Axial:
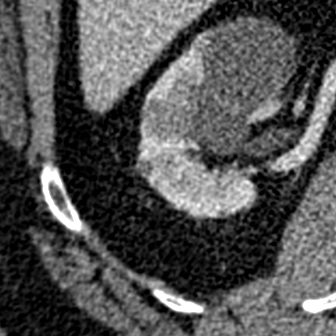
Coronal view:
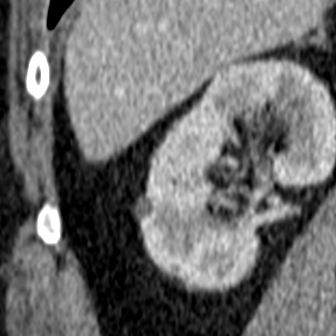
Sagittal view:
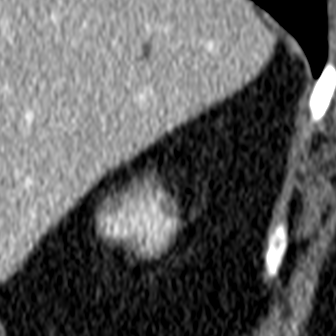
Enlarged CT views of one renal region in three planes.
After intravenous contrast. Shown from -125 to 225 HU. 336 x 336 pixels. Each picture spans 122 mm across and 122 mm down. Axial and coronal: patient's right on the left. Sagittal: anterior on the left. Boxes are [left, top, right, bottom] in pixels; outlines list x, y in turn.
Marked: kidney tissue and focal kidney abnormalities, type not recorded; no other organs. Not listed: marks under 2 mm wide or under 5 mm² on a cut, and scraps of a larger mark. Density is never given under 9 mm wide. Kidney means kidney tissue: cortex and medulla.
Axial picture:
Right kidney tissue: outline [206, 31, 206, 37, 201, 46, 201, 83, 196, 86, 191, 93, 191, 110, 193, 112, 193, 117, 191, 119, 191, 136, 193, 141, 184, 148, 184, 155, 190, 159, 199, 159, 205, 167, 211, 170, 238, 170, 242, 176, 246, 176, 251, 181, 251, 185, 255, 187, 255, 201, 247, 210, 239, 211, 237, 215, 228, 216, 222, 208, 219, 210, 216, 217, 193, 217, 189, 215, 187, 211, 174, 206, 172, 202, 163, 197, 163, 193, 158, 187, 160, 182, 157, 179, 150, 182, 146, 177, 154, 170, 152, 163, 146, 159, 137, 160, 137, 155, 141, 147, 141, 117, 143, 115, 143, 102, 146, 101, 150, 95, 150, 90, 154, 86, 154, 82, 169, 69, 169, 65, 176, 60, 180, 54, 186, 52, 189, 43, 197, 35, 197, 33], cut through its interpolar region.
The right kidney has a focal lesion of 0.7 x 0.6 cm, posterolateral part, at [133, 157, 156, 178].
Right renal focal lesion, at [150, 177, 162, 191]; smaller than 5 mm in this plane.
Focal lesion of the right kidney, anteromedial part, 5.2 x 3.4 cm, outline [238, 17, 255, 17, 279, 26, 285, 32, 292, 48, 292, 68, 279, 96, 262, 111, 249, 117, 251, 132, 242, 146, 238, 150, 231, 152, 210, 152, 198, 146, 191, 137, 191, 118, 193, 116, 193, 113, 191, 111, 191, 92, 193, 88, 201, 82, 201, 45, 206, 34, 220, 23, 230, 19, 236, 19]; mean about 10 HU, near water density.
Focal lesion of the right kidney, at [215, 206, 229, 221]; under 5 mm on this cut.
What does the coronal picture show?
Right kidney tissue: outline [249, 64, 304, 65, 324, 83, 329, 101, 335, 108, 335, 112, 335, 160, 328, 178, 318, 185, 311, 189, 289, 188, 277, 180, 271, 170, 272, 164, 283, 150, 288, 137, 282, 118, 280, 116, 271, 115, 249, 115, 239, 120, 231, 130, 215, 163, 211, 167, 209, 177, 211, 204, 209, 207, 211, 209, 233, 209, 239, 211, 243, 215, 250, 224, 255, 235, 253, 256, 251, 265, 242, 279, 223, 289, 203, 289, 193, 286, 169, 274, 154, 260, 147, 247, 142, 243, 139, 220, 141, 218, 146, 218, 152, 211, 153, 204, 145, 200, 146, 189, 152, 170, 152, 163, 155, 154, 161, 148, 167, 137, 175, 129, 176, 124, 192, 107, 198, 103, 209, 85, 216, 78, 233, 66].
- 0.7 x 0.6 cm focal lesion of the right kidney, lateral part, at [133, 199, 155, 220].
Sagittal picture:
Right kidney tissue: outline [141, 189, 160, 189, 162, 191, 166, 200, 161, 203, 160, 209, 167, 217, 171, 218, 174, 223, 169, 246, 160, 255, 147, 255, 139, 251, 132, 251, 116, 238, 104, 237, 100, 229, 99, 215, 104, 206, 112, 205, 124, 197, 131, 196].
Right renal focal lesion, at [103, 236, 119, 248]; under 5 mm on this cut.
The right kidney has a focal lesion of 0.7 x 0.6 cm, posterior part, at [157, 199, 180, 220].
Axial [133, 157, 156, 178], coronal [133, 199, 155, 220] and sagittal [157, 199, 180, 220] show the same focal lesion: right kidney, lateral part, at the junction of the lower pole and interpolar region, transverse 7 mm, AP 7 mm, craniocaudal 6 mm.